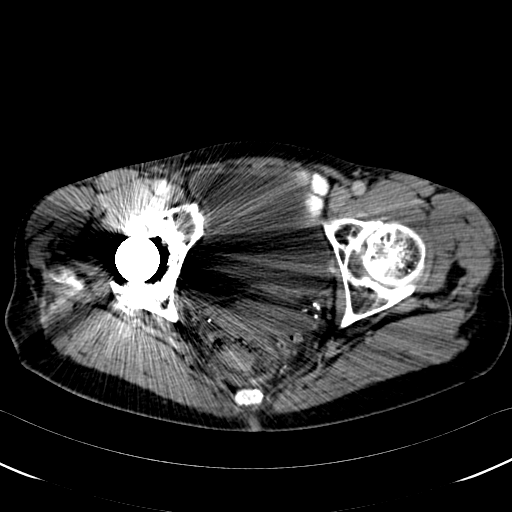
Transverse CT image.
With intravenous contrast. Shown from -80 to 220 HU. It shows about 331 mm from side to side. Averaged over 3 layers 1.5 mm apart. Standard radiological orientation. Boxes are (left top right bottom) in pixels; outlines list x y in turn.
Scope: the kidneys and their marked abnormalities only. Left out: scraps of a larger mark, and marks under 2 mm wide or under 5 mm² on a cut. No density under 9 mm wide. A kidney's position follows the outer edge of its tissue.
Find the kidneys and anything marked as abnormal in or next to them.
This slice is roughly 10 cm below the level of the kidneys and shows no kidney.